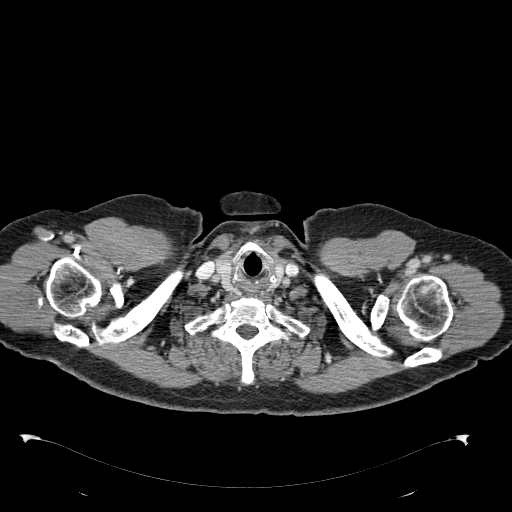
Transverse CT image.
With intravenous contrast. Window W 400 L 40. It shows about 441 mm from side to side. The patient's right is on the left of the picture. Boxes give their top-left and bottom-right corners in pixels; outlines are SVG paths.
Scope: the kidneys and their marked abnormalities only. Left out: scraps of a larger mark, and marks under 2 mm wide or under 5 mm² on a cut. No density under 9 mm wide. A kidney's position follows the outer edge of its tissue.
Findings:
This slice is about 25 cm above the level of the kidneys and shows no kidney.